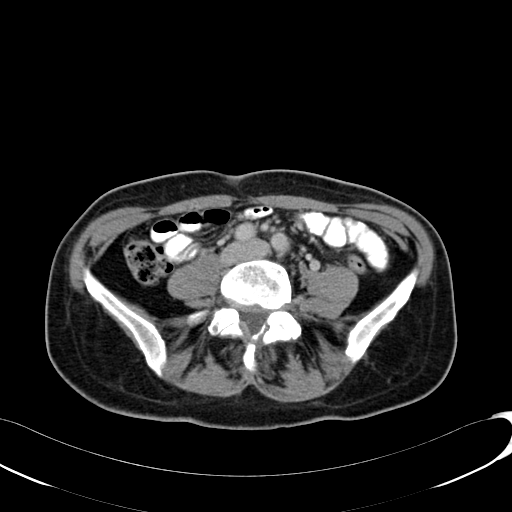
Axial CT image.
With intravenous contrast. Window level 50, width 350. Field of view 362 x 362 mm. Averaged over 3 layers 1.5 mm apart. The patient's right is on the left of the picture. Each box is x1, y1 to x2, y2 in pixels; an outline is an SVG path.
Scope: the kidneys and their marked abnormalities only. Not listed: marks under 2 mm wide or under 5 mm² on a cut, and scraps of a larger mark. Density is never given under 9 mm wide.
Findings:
This slice is about 5 cm below the level of the kidneys and shows no kidney.